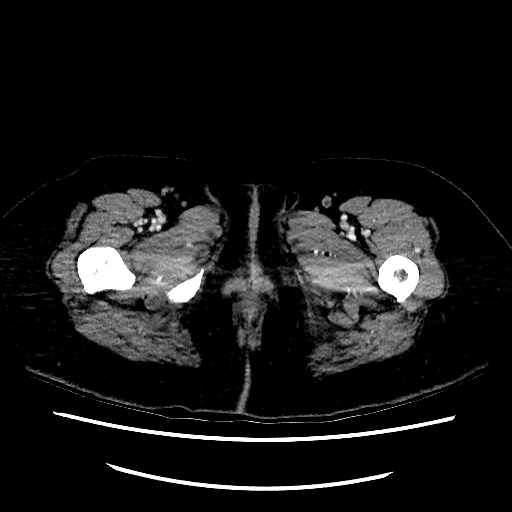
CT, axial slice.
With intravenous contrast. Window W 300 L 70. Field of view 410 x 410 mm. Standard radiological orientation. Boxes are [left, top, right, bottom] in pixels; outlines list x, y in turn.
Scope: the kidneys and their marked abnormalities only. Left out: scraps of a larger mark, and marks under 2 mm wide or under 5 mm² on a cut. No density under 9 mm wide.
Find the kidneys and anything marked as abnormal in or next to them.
The slice lies below the level of the kidneys, by about 20 cm; no kidney tissue is cut.